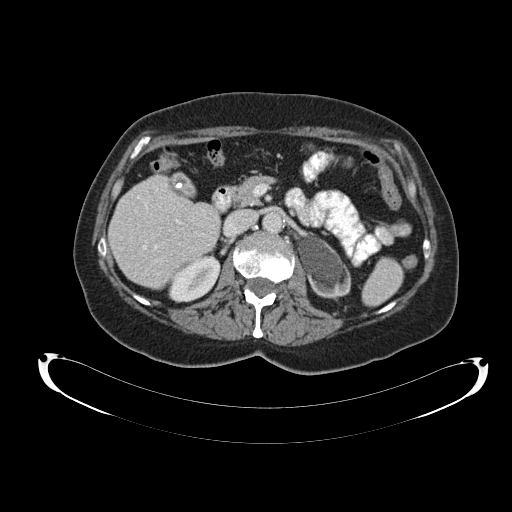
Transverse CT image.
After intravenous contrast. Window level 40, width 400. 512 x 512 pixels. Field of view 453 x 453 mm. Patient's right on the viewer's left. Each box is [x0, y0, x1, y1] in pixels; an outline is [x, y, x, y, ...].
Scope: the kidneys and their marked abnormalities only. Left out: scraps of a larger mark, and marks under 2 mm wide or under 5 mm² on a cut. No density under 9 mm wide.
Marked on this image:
Right kidney tissue: [168, 255, 222, 304], at the level of its upper pole. Left kidney tissue: [306, 264, 354, 300].
No focal abnormality is marked in either kidney on this image.